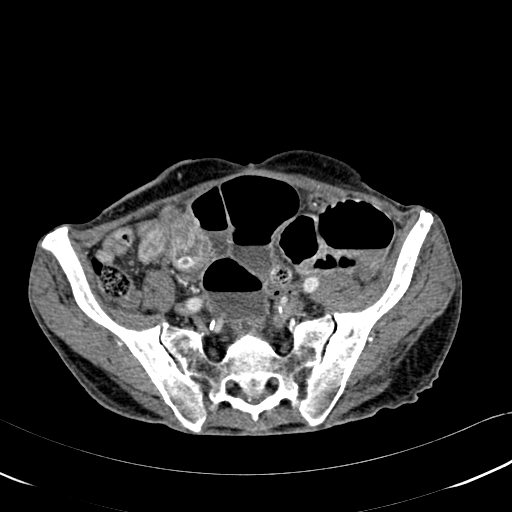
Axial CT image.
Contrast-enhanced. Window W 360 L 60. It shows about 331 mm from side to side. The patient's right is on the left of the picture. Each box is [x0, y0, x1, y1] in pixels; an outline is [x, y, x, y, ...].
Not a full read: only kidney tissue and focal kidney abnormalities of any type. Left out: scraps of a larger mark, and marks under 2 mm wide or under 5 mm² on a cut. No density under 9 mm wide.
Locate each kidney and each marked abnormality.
The slice lies below the level of the kidneys, by about 12 cm; no kidney tissue is cut.